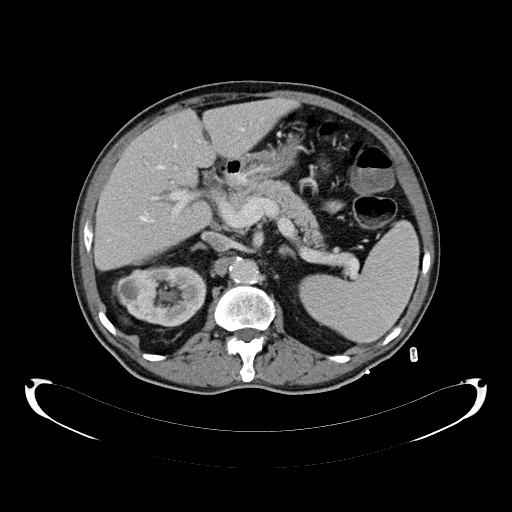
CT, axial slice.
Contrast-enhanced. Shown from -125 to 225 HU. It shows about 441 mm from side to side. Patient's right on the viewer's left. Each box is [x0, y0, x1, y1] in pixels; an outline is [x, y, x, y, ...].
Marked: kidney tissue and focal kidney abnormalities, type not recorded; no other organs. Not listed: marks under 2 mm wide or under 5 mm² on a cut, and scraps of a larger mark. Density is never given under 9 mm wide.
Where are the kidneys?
Right kidney tissue: outline [165, 267, 185, 267, 191, 269, 202, 277, 206, 285, 206, 297, 200, 310, 178, 326, 163, 326, 158, 323, 148, 323, 147, 321, 135, 317, 124, 307, 118, 300, 116, 295, 116, 285, 118, 281, 123, 277, 139, 270]. The left kidney ends at about this level.
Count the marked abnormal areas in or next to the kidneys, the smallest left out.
Two.
- The right kidney has a lesion of 19 x 16 mm, lateral part, at [119, 278, 140, 302]; mean about 35 HU, lower than the kidney tissue beside it (about 115 HU).
- Lesion of the right kidney, at [119, 315, 132, 326]; seen only at its margin on this cut.